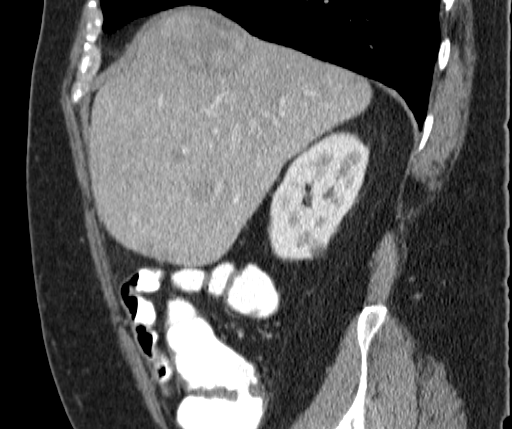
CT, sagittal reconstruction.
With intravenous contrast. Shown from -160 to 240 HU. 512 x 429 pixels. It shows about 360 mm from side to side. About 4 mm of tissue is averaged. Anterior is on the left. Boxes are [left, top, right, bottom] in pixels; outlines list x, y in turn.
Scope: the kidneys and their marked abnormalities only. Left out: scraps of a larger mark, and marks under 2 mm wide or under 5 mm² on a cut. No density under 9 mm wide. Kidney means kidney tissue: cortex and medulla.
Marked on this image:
Right kidney tissue: outline [341, 133, 354, 135, 362, 143, 365, 144, 368, 150, 366, 173, 361, 183, 360, 191, 357, 198, 352, 207, 338, 225, 328, 245, 318, 245, 311, 249, 311, 252, 313, 255, 312, 259, 290, 260, 281, 258, 276, 254, 271, 242, 270, 226, 272, 222, 271, 207, 273, 196, 283, 181, 288, 169, 298, 156, 322, 139, 330, 135].
[{"finding": "lesion", "kidney": "right", "notes": "seen only at its margin on this cut", "location": "[310, 244, 327, 257]"}]